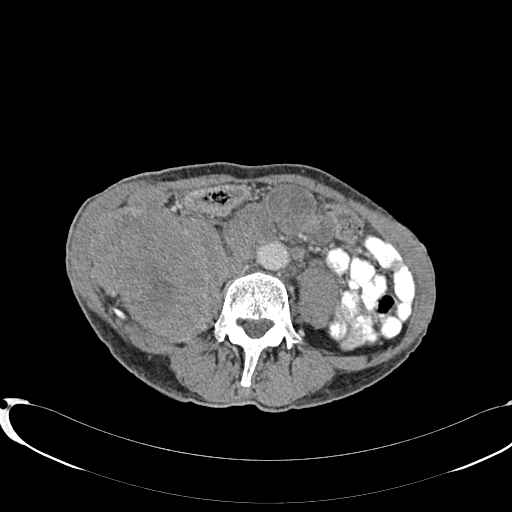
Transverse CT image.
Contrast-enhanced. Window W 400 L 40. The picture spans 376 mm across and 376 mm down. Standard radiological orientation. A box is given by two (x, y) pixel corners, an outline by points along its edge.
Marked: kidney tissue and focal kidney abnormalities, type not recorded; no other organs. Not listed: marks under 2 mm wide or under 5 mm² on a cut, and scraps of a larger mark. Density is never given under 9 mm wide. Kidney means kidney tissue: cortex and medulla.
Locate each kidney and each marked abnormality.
This slice is about 3 cm below the level of the kidneys and shows no kidney.